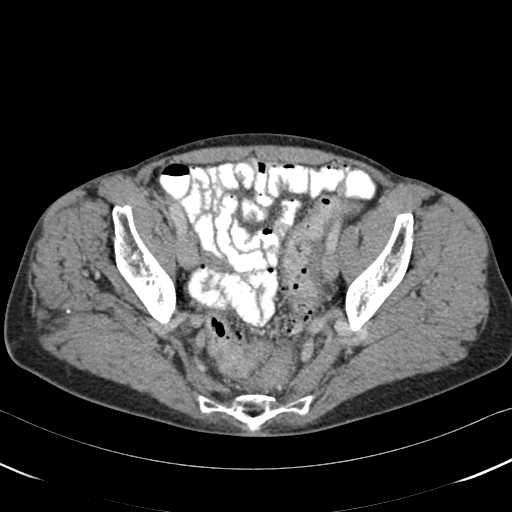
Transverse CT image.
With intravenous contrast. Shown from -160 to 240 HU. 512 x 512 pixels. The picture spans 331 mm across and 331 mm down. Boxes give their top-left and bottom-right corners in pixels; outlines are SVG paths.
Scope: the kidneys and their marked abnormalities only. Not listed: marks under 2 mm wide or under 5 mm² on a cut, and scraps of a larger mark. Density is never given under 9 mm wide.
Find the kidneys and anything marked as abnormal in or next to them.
No kidney is on this slice, which lies roughly 6 cm below the level of the kidneys.